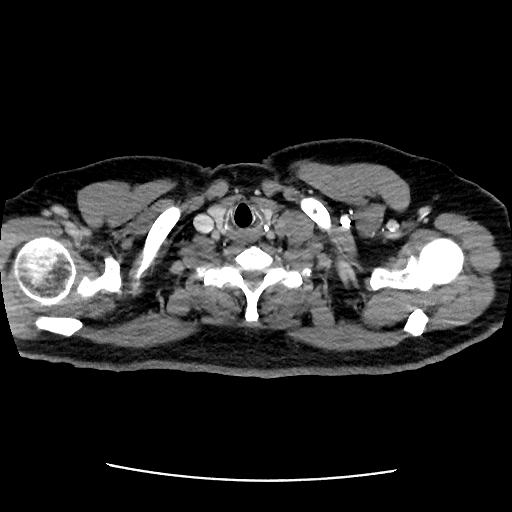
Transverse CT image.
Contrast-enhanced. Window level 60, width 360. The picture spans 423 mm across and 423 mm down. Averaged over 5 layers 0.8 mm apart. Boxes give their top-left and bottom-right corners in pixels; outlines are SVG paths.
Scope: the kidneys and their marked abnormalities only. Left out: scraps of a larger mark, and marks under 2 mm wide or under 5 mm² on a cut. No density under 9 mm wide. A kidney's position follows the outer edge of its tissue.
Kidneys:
No kidney is on this slice, which lies about 28 cm above the level of the kidneys.